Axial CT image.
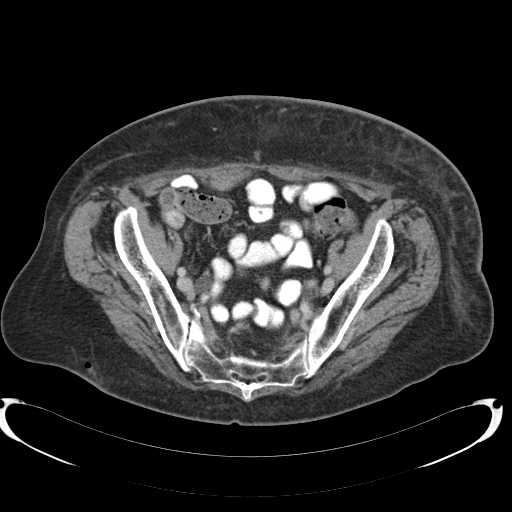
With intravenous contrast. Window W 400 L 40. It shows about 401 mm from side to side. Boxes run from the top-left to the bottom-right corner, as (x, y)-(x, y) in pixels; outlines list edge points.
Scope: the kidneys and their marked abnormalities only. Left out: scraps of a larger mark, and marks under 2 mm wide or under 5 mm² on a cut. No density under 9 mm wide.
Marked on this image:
No kidney is on this slice, which lies roughly 8 cm below the level of the kidneys.